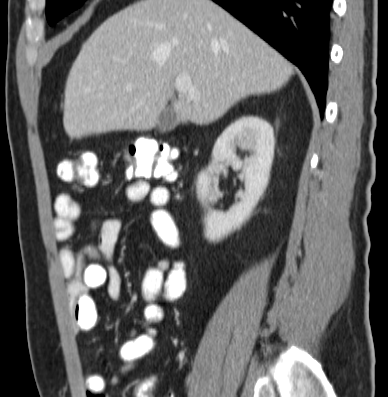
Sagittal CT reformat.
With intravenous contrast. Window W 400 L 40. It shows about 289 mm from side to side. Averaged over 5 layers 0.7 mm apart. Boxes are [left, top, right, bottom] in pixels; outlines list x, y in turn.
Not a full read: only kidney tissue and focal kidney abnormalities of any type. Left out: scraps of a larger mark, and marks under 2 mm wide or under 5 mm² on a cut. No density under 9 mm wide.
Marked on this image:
Right kidney tissue: outline [246, 115, 257, 116, 265, 121, 274, 131, 274, 159, 268, 183, 263, 195, 250, 217, 237, 229, 220, 241, 209, 241, 205, 233, 205, 205, 201, 200, 197, 189, 198, 173, 203, 169, 210, 170, 213, 176, 213, 181, 209, 188, 208, 198, 211, 201, 212, 205, 220, 212, 225, 213, 234, 203, 240, 200, 241, 196, 244, 194, 244, 191, 246, 189, 242, 177, 237, 171, 231, 169, 230, 164, 228, 162, 216, 161, 213, 157, 213, 150, 215, 143, 220, 135, 232, 123].
No focal lesion is recorded in the right kidney on this cut.